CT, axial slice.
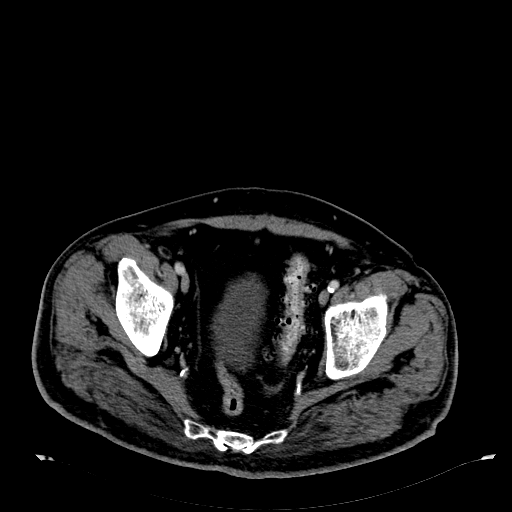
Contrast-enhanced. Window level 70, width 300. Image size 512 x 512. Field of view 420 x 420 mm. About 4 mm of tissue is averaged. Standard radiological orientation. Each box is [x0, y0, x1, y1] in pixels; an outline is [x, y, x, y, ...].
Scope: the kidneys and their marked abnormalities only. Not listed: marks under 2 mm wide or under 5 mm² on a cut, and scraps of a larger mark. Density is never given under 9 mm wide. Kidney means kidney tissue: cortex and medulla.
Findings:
The slice lies below the level of the kidneys, by roughly 15 cm; no kidney tissue is cut.